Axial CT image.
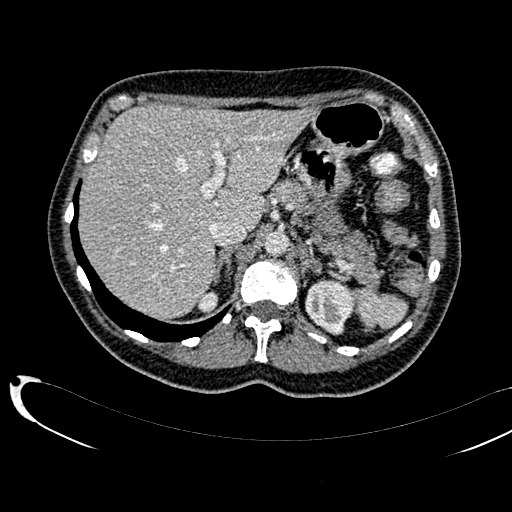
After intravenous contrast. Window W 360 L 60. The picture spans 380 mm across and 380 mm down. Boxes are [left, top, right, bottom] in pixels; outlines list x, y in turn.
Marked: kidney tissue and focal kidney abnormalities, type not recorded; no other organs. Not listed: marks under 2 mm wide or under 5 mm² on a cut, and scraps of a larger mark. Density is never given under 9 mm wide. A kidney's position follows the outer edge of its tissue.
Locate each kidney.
Right kidney tissue: [198, 292, 219, 313], at the level of its upper third. Left kidney [305, 280, 354, 335], cut through its upper third.
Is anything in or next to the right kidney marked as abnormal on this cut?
No. The right kidney shows no marked lesion here.
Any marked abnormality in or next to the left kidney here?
No. No lesion is recorded in the left kidney on this cut.